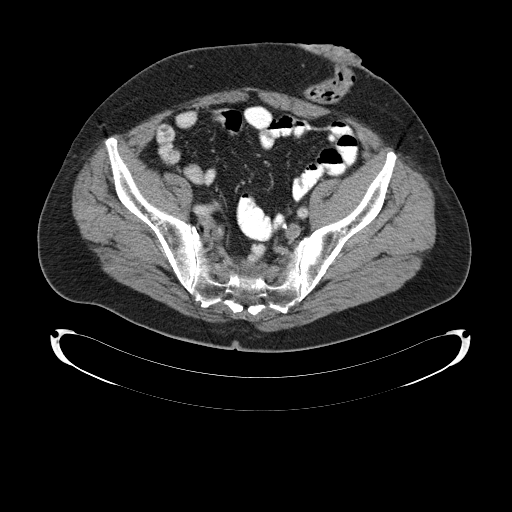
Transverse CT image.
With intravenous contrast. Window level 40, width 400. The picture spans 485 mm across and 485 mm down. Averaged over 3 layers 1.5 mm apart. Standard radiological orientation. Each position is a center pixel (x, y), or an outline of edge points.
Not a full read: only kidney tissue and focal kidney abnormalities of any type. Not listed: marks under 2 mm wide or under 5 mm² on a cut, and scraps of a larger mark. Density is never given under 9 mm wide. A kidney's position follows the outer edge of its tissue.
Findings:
The slice lies below the level of the kidneys, by about 9 cm; no kidney tissue is cut.